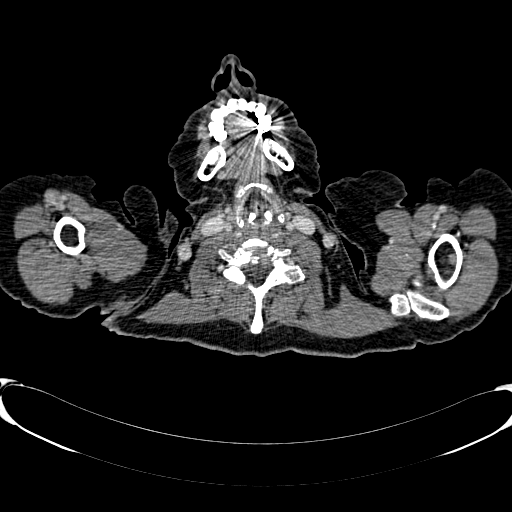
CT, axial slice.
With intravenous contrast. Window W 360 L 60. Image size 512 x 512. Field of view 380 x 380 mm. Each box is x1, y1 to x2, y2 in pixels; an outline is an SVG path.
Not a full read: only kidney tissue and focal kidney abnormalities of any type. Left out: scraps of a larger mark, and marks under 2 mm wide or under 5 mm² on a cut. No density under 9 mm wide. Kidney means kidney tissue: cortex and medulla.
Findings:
The slice lies above the level of the kidneys, by roughly 22 cm; no kidney tissue is cut.